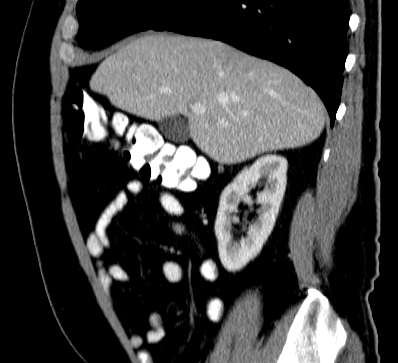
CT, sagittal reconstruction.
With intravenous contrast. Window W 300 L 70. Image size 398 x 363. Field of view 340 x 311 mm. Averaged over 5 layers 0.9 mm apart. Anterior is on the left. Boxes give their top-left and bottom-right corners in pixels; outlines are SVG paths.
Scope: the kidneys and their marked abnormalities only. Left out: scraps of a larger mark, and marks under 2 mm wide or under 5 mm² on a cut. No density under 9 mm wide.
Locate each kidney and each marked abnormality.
Right kidney tissue: outline M264 155H277L287 162L288 167L285 194L280 203L278 214L271 228L269 237L258 254L254 259L247 262L240 270L231 271L223 265V262L220 259L218 251V242L215 234V220L221 200V195L226 187L239 175L242 170L249 167L252 163Z.
No focal abnormality is recorded in the right kidney on this cut.